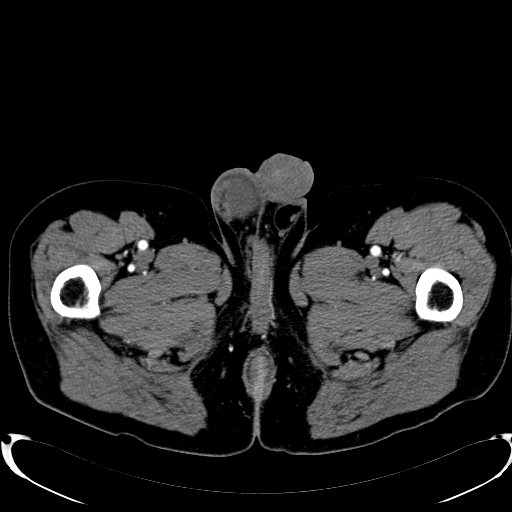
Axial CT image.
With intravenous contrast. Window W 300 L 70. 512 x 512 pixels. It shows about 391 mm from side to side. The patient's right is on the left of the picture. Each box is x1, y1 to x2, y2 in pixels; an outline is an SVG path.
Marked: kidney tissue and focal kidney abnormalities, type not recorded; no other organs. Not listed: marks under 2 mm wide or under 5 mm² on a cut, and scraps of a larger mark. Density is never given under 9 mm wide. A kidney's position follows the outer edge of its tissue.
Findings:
The slice lies below the level of the kidney, by roughly 24 cm; no kidney tissue is cut.